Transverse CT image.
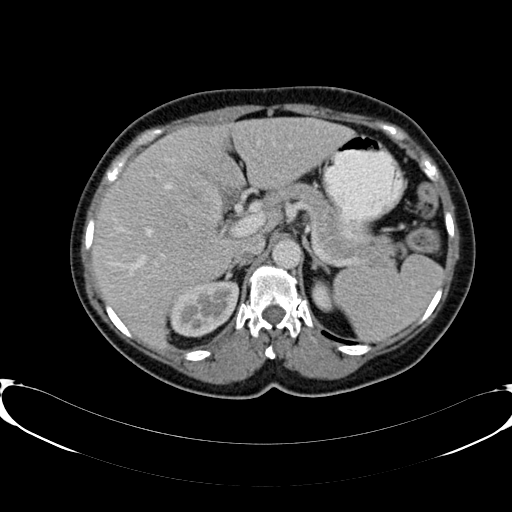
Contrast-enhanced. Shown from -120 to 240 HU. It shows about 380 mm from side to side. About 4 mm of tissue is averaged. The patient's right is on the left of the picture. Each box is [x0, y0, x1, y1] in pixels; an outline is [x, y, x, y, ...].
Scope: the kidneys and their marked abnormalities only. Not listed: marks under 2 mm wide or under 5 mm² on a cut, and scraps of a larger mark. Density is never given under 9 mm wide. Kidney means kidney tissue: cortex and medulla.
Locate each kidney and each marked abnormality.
Right kidney tissue: [169, 280, 241, 339], at the level of its upper pole. Left kidney tissue: [311, 278, 335, 312], cut through its upper pole.
No focal abnormality is marked in either kidney on this image.